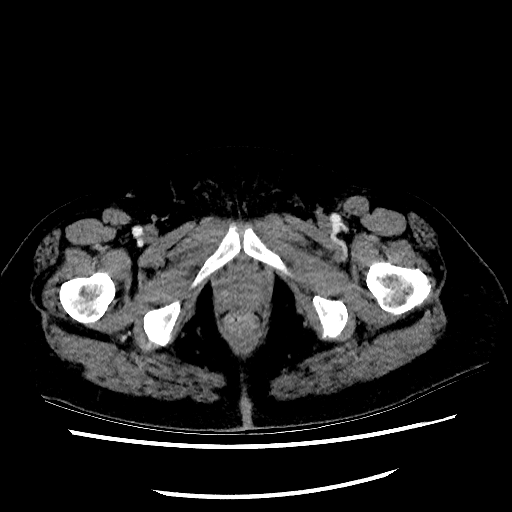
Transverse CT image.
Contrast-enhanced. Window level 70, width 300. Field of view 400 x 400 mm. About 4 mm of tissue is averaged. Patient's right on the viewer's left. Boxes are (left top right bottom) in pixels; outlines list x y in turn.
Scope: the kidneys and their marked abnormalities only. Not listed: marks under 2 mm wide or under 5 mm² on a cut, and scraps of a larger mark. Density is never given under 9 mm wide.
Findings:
No kidney is on this slice, which lies about 18 cm below the level of the kidneys.